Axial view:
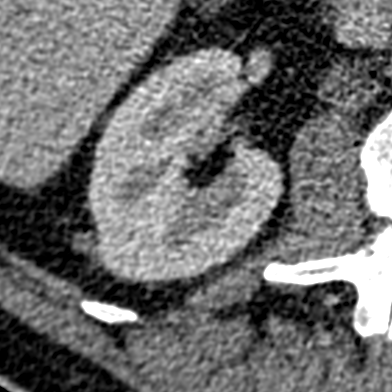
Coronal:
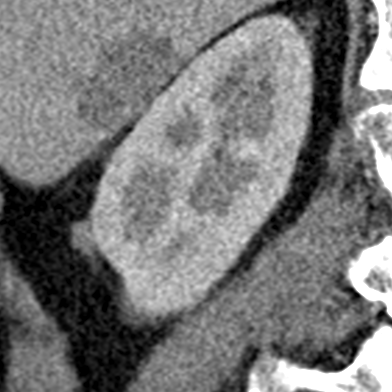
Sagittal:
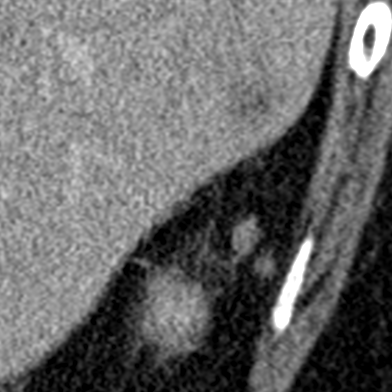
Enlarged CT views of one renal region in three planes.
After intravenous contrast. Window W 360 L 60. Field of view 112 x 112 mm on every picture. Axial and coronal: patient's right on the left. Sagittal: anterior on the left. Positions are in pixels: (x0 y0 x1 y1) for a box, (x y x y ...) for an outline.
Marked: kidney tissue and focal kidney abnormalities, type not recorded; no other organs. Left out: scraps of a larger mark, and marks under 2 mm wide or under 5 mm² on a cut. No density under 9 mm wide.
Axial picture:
Right kidney (86 45 289 287), at the level of its interpolar region.
- The right kidney has a focal abnormality of 6 x 6 mm, posterolateral part, at (71 231 94 254); marked on only a few slices.
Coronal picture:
Right kidney tissue: (86 10 319 314).
The right kidney has a focal abnormality of 8 x 7 mm, lateral part, at (69 219 102 246).
Focal abnormality of the right kidney, at point (84, 248); drawn on only a few slices.
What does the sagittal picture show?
Right kidney tissue: (131 276 216 351).
- Focal abnormality of the right kidney, 9 x 8 mm, at (228 218 260 246); on this cut it lies apart from the kidney tissue, which it reaches on other slices.
- Right renal focal abnormality, at point (244, 248); drawn on only a few slices.
Axial (71 231 94 254), coronal point (84, 248) and sagittal point (244, 248) show the same focal abnormality: right kidney, posterolateral interpolar region, 6 x 6 mm on the axial cut, marked on only a few slices.